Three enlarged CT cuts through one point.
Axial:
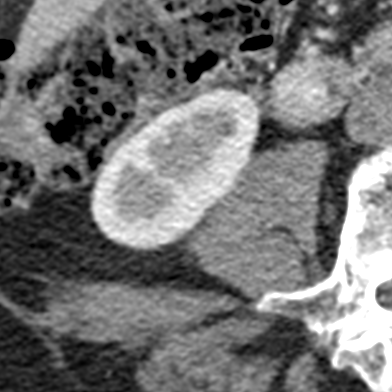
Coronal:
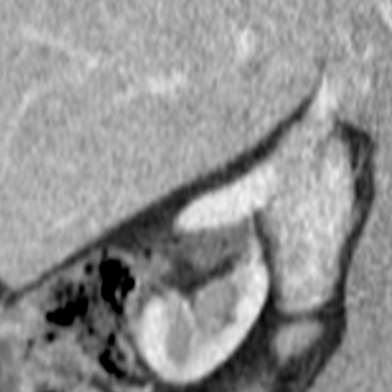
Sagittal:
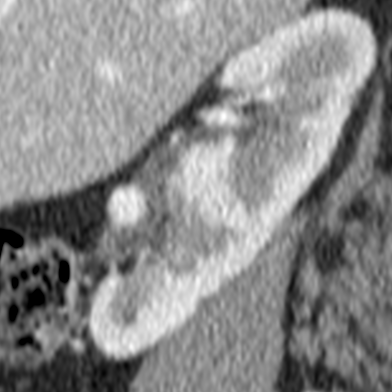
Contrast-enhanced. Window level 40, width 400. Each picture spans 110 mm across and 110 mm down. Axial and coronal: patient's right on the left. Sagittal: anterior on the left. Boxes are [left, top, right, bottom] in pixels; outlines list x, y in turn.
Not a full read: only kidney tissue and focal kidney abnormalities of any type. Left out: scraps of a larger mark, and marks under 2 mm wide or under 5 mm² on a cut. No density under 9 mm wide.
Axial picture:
Right kidney [88, 85, 261, 255]; the slice crosses its lower third.
Right renal abnormality, at [217, 120, 236, 139]; under 5 mm on this cut.
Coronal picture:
Right kidney tissue: [132, 244, 271, 391].
- Abnormality of the right kidney, at [218, 306, 237, 326]; smaller than 5 mm in this plane.
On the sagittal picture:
The right renal parenchyma is at [86, 6, 380, 361].
- Abnormality of the right kidney, at [120, 306, 138, 326]; smaller than 5 mm in this plane.
The abnormality at [217, 120, 236, 139] (axial), [218, 306, 237, 326] (coronal) and [120, 306, 138, 326] (sagittal) is one and the same: right kidney, anteromedial lower third, axial size under 5 mm.